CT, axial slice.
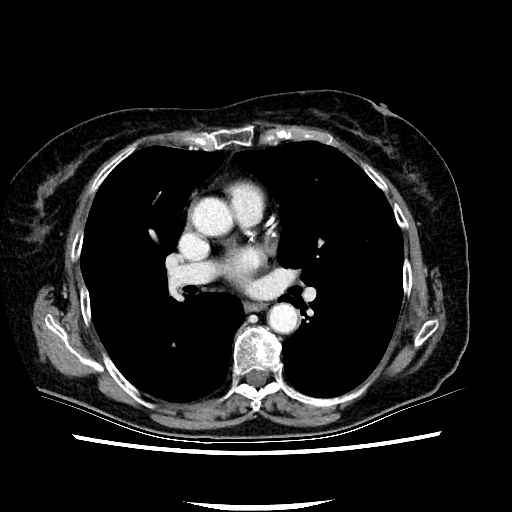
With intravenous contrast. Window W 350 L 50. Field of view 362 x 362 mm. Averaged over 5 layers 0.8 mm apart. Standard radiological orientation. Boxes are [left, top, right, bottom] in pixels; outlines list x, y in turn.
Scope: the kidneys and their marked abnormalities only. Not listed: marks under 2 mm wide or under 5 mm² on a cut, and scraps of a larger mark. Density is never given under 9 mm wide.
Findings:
This slice is about 14 cm above the level of the kidneys and shows no kidney.